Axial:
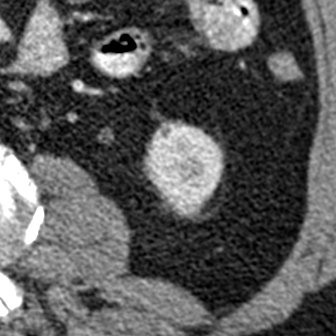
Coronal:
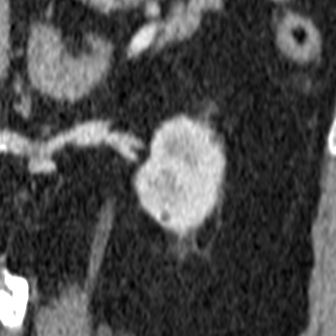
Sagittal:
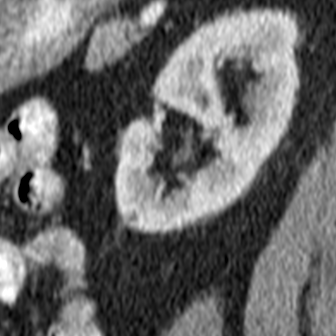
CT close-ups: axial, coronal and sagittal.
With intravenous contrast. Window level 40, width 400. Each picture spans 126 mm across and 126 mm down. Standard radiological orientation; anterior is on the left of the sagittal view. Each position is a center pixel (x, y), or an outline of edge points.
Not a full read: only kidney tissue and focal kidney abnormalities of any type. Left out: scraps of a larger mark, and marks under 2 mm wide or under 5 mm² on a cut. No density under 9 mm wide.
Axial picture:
Left kidney tissue: outline (169, 124) (185, 124) (193, 126) (199, 131) (211, 136) (220, 148) (220, 152) (222, 154) (222, 164) (218, 172) (220, 182) (206, 201) (201, 211) (195, 217) (184, 215) (165, 198) (151, 182) (148, 174) (148, 151) (151, 147) (151, 140) (160, 132) (164, 137) (167, 137) (170, 133) (170, 130) (167, 129), cut through its lower third.
- Focal abnormality of the left kidney, at center (165, 133); under 5 mm on this cut.
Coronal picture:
Left kidney tissue: outline (180, 117) (208, 132) (211, 135) (211, 139) (220, 147) (223, 157) (223, 177) (219, 183) (218, 194) (212, 207) (211, 216) (202, 221) (189, 233) (174, 232) (170, 230) (164, 223) (169, 219) (169, 216) (167, 214) (164, 214) (161, 219) (151, 214) (138, 190) (136, 175) (148, 162) (157, 140) (157, 134) (164, 127) (165, 123).
Left renal focal abnormality, at center (165, 217); under 5 mm on this cut.
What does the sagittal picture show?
Left kidney tissue: outline (264, 8) (277, 9) (292, 18) (292, 21) (297, 29) (297, 40) (294, 44) (297, 69) (297, 84) (294, 88) (294, 102) (291, 108) (290, 121) (275, 148) (268, 160) (255, 175) (250, 187) (226, 205) (205, 217) (191, 222) (188, 225) (180, 226) (176, 229) (160, 232) (145, 232) (136, 229) (132, 223) (137, 219) (136, 216) (134, 214) (131, 214) (128, 218) (123, 216) (122, 211) (119, 208) (115, 189) (117, 159) (120, 152) (123, 135) (135, 121) (148, 122) (156, 126) (161, 131) (150, 146) (148, 152) (148, 174) (158, 185) (167, 189) (178, 189) (183, 182) (193, 180) (198, 170) (205, 165) (212, 163) (217, 156) (216, 140) (213, 137) (206, 135) (204, 120) (196, 114) (185, 113) (180, 109) (174, 109) (169, 105) (163, 104) (162, 100) (157, 96) (161, 90) (158, 82) (188, 37) (196, 35) (199, 30) (206, 25) (213, 25) (220, 18) (229, 16) (232, 13) (240, 13) (248, 9).
- Focal abnormality of the left kidney, at center (133, 217); smaller than 5 mm in this plane.
Axial center (165, 133), coronal center (165, 217) and sagittal center (133, 217) show the same focal abnormality: left kidney, anteromedial lower third, under 5 mm on the axial cut.